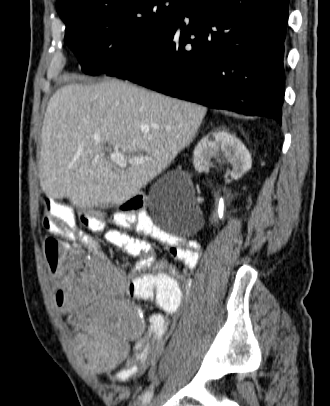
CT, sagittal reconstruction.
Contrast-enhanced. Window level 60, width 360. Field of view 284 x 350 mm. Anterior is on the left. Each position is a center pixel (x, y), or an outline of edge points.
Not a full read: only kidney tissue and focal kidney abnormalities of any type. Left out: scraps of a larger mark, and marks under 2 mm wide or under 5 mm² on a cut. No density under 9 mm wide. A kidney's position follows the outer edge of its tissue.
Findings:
Right kidney tissue: outline (219, 127) (230, 129) (232, 132) (236, 134) (244, 143) (252, 157) (251, 168) (245, 173) (242, 178) (227, 179) (232, 171) (232, 168) (229, 164) (228, 158) (222, 153) (215, 157) (212, 157) (211, 164) (206, 169) (202, 171) (197, 171) (195, 169) (193, 155) (197, 143) (208, 132).
The right kidney has a focal lesion of 62 x 47 mm, outline (174, 169) (188, 171) (189, 174) (192, 174) (190, 178) (194, 185) (195, 196) (197, 201) (200, 202) (199, 205) (204, 216) (200, 230) (196, 235) (193, 237) (189, 237) (187, 240) (181, 240) (161, 230) (152, 218) (149, 208) (146, 204) (146, 199) (150, 188) (158, 180) (159, 176); mean about 15 HU, near water density. The right kidney has a focal lesion of 7 x 7 mm, at center (212, 137).